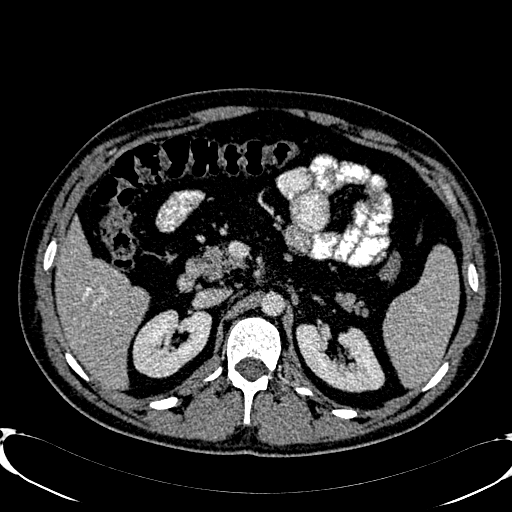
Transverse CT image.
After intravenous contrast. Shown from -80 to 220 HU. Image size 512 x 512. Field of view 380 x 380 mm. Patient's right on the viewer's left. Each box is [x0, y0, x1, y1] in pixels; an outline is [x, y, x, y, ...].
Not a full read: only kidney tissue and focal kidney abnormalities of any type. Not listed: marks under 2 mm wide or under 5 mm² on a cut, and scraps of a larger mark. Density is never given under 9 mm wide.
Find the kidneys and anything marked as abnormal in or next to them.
The right renal parenchyma is at [131, 309, 214, 380]. Left kidney [294, 323, 386, 393], at the level of its interpolar region.
No focal abnormality is marked in either kidney on this image.